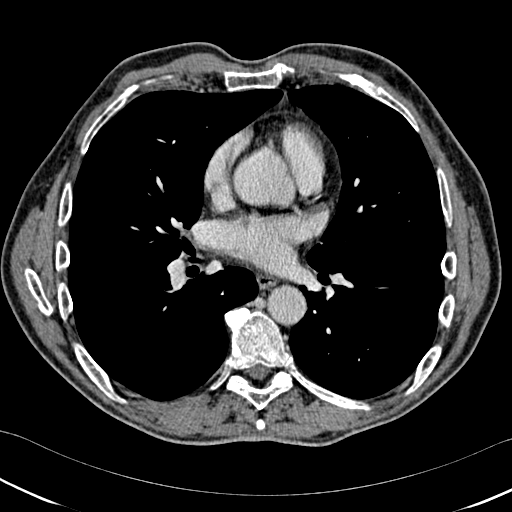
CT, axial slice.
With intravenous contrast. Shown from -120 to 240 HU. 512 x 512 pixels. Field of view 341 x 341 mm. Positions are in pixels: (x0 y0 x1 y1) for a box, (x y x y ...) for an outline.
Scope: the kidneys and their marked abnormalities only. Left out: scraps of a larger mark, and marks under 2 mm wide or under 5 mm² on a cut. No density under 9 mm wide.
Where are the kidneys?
No kidney is on this slice, which lies roughly 11 cm above the level of the kidneys.
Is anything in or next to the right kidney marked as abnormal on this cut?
No.
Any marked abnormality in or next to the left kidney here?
No.